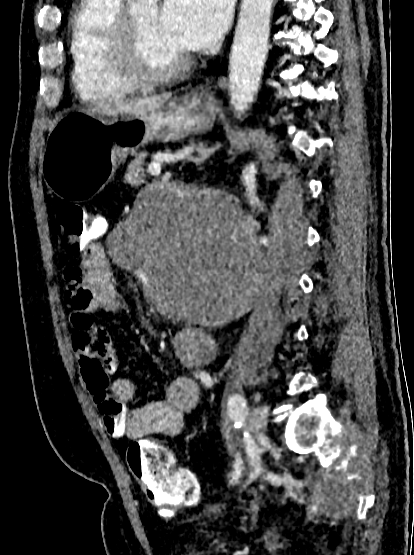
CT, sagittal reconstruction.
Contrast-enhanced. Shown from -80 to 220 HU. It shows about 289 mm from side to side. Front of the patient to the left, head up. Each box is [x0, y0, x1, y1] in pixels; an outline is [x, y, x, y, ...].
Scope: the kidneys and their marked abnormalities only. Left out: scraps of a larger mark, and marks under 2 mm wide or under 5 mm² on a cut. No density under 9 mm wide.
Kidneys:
The left renal parenchyma is at [241, 167, 264, 223].
The left kidney has a focal lesion of 132 x 107 mm, outline [151, 183, 167, 183, 173, 186, 213, 189, 225, 192, 229, 196, 233, 197, 231, 202, 237, 210, 247, 212, 255, 216, 260, 228, 259, 233, 265, 241, 264, 256, 269, 260, 269, 264, 266, 276, 265, 293, 263, 297, 254, 307, 243, 316, 216, 329, 208, 329, 206, 331, 205, 333, 208, 335, 219, 352, 208, 364, 202, 366, 183, 363, 183, 360, 177, 348, 176, 334, 184, 328, 178, 324, 164, 322, 157, 314, 152, 314, 153, 309, 149, 304, 145, 292, 135, 279, 135, 276, 125, 272, 111, 261, 111, 253, 108, 245, 110, 236, 117, 226, 129, 217, 141, 189, 144, 186]; average density 55 HU.